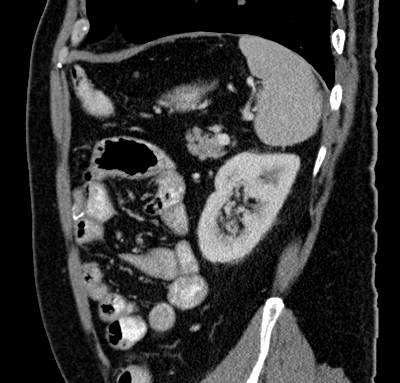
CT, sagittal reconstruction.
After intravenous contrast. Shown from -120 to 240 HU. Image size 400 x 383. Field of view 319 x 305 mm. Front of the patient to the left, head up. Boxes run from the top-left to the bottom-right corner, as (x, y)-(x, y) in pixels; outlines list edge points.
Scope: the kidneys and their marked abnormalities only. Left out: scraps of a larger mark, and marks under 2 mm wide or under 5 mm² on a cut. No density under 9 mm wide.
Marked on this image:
Left kidney tissue: outline (246, 151) (292, 154) (299, 159) (300, 166) (292, 184) (291, 190) (285, 198) (273, 223) (263, 234) (252, 251) (245, 257) (232, 260) (229, 263) (211, 263) (206, 259) (201, 252) (199, 246) (198, 226) (200, 217) (208, 199) (215, 190) (215, 176) (221, 170) (222, 166) (231, 158).
The left kidney shows no marked focal lesion here.